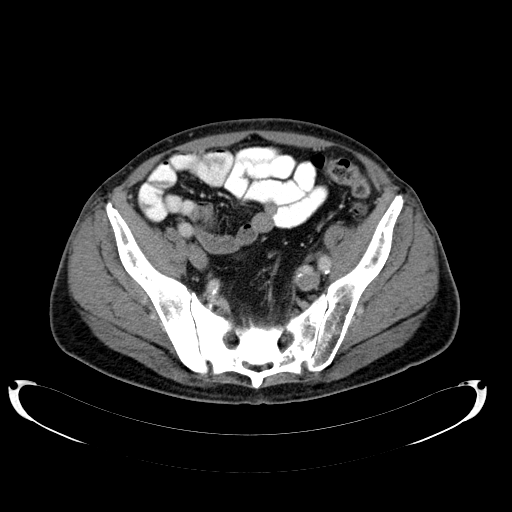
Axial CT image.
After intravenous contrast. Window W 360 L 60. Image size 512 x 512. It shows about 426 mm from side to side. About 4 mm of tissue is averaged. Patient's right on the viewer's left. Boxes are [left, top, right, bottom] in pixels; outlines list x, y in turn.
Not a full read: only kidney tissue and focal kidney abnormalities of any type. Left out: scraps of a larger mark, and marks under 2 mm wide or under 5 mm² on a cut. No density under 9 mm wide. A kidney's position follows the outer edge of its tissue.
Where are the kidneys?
The slice lies below the level of the kidneys, by roughly 9 cm; no kidney tissue is cut.
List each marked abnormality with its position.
None.